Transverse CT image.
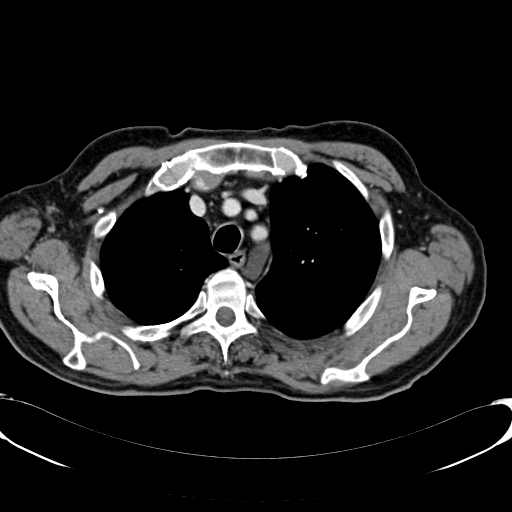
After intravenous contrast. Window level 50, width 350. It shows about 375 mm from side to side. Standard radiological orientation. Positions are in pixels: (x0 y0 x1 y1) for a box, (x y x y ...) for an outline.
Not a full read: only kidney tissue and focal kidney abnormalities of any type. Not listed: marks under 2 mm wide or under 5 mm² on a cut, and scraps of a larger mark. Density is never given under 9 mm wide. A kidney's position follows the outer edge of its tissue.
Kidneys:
No kidney is on this slice, which lies roughly 22 cm above the level of the kidneys.